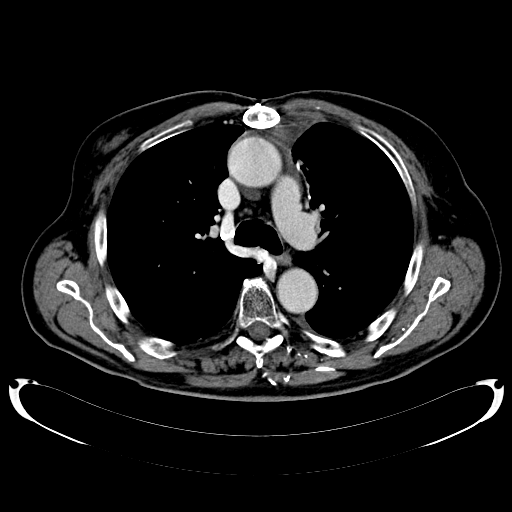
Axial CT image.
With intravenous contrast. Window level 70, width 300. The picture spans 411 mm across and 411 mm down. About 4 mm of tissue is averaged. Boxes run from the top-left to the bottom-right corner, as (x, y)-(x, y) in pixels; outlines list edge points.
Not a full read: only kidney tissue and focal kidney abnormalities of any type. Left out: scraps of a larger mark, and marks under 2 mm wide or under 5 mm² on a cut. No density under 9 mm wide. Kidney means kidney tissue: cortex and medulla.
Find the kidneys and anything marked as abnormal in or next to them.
No kidney is on this slice, which lies roughly 18 cm above the level of the kidneys.